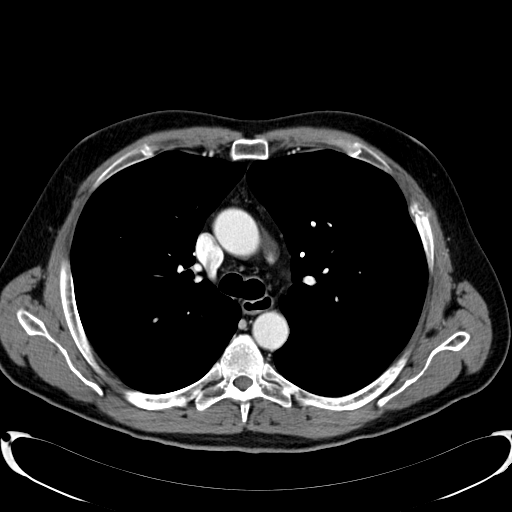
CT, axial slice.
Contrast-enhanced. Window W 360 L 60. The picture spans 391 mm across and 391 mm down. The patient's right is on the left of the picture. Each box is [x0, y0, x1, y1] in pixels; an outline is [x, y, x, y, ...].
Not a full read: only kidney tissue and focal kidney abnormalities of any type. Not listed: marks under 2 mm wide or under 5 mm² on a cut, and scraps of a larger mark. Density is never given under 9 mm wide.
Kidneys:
No kidney is on this slice, which lies roughly 21 cm above the level of the kidney.